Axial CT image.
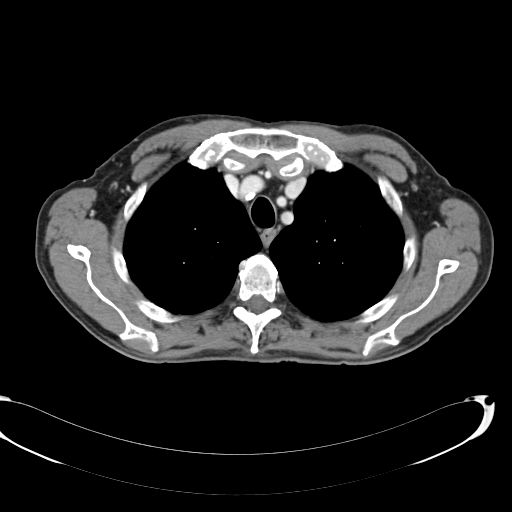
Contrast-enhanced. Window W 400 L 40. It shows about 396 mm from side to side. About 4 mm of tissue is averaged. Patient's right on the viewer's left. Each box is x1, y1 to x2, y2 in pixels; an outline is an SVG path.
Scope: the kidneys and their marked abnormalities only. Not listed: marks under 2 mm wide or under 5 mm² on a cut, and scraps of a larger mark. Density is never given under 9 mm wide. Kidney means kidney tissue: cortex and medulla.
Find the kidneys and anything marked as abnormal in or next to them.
The slice lies above the level of the kidney, by about 22 cm; no kidney tissue is cut.